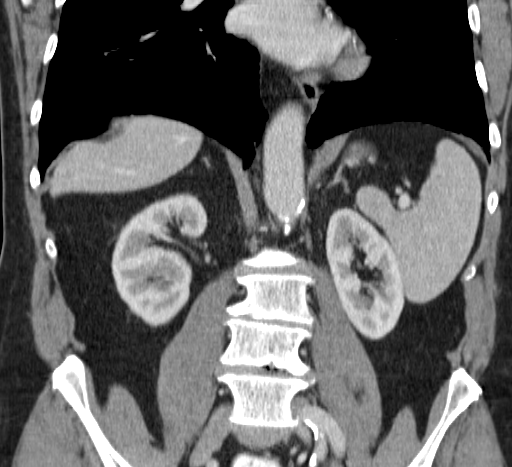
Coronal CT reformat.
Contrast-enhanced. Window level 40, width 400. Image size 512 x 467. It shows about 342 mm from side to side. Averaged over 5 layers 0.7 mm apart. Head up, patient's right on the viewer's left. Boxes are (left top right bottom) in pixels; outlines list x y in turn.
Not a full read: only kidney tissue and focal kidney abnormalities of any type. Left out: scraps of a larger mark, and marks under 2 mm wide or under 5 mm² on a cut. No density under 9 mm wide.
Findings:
Right kidney (110 193 209 329). The left renal parenchyma is at (324 205 406 342).
The right kidney shows no marked lesion here.